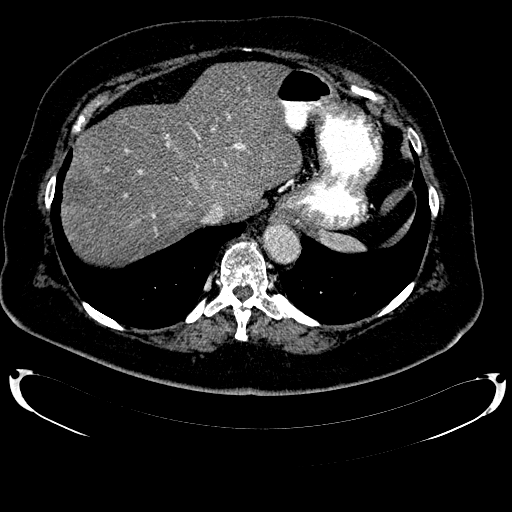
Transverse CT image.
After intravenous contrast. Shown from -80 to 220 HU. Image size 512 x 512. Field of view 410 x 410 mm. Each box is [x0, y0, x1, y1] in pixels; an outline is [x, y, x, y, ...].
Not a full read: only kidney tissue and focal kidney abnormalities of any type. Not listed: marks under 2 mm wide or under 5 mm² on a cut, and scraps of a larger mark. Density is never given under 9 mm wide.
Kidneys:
No kidney is on this slice, which lies about 7 cm above the level of the kidney.